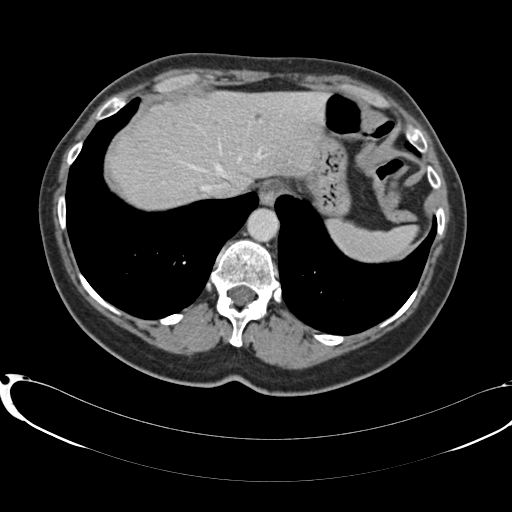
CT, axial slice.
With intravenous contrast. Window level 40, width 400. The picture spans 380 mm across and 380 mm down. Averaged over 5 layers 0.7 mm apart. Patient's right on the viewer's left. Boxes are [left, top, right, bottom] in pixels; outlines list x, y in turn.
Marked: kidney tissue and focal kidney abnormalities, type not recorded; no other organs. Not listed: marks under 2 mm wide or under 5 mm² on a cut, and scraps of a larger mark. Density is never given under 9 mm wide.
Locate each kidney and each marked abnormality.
The slice lies above the level of the kidneys, by roughly 5 cm; no kidney tissue is cut.